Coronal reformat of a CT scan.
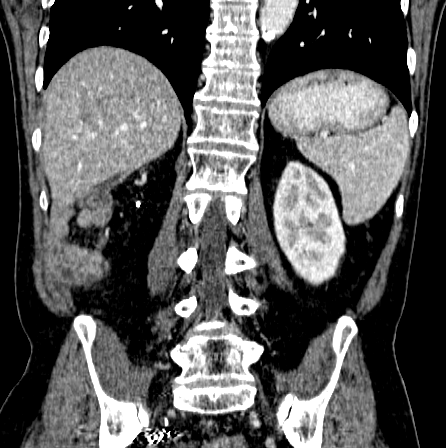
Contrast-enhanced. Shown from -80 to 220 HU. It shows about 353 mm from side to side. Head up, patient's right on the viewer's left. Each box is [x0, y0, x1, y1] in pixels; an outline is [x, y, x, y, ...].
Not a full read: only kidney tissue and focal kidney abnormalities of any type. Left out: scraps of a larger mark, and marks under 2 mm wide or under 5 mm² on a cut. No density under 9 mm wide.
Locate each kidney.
No right kidney on this image. Left kidney tissue: outline [292, 161, 298, 161, 303, 165, 307, 165, 315, 172, 320, 174, 324, 181, 327, 183, 328, 187, 331, 190, 339, 218, 341, 220, 343, 232, 345, 234, 345, 252, 339, 261, 336, 273, 326, 281, 320, 281, 315, 283, 308, 281, 300, 275, 296, 271, 288, 257, 286, 256, 276, 235, 274, 212, 275, 197, 278, 192, 280, 180, 283, 177, 286, 166].
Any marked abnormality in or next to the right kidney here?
No.
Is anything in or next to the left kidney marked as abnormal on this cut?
No. The left kidney shows no marked focal lesion here.